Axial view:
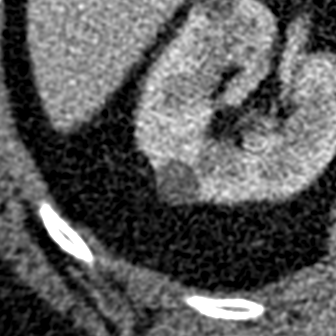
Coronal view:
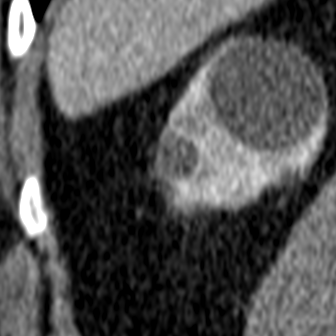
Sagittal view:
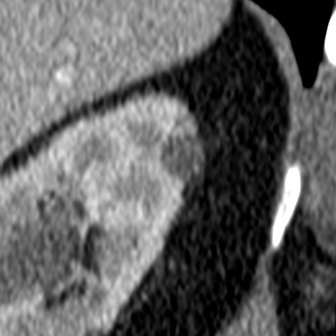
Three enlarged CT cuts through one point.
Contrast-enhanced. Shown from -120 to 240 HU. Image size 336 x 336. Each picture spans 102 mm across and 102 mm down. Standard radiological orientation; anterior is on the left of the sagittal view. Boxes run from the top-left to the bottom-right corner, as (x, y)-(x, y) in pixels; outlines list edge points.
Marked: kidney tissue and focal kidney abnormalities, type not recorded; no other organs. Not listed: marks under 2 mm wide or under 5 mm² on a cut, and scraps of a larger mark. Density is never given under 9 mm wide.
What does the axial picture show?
Right kidney tissue: outline (239, 0) (254, 0) (270, 16) (270, 26) (273, 30) (273, 43) (270, 48) (273, 53) (257, 67) (247, 67) (243, 70) (228, 70) (221, 77) (213, 99) (213, 116) (211, 118) (211, 135) (215, 142) (231, 140) (238, 144) (255, 132) (260, 132) (264, 129) (274, 129) (285, 118) (293, 105) (293, 96) (296, 91) (296, 84) (293, 79) (299, 67) (318, 54) (328, 54) (335, 60) (335, 153) (330, 159) (327, 167) (298, 196) (283, 201) (214, 201) (212, 199) (200, 199) (198, 172) (193, 165) (185, 160) (172, 160) (155, 170) (152, 168) (151, 161) (141, 144) (141, 133) (139, 131) (141, 97) (144, 93) (146, 76) (151, 71) (157, 57) (177, 35) (183, 23) (193, 11) (213, 26) (219, 26) (231, 17) (239, 4).
Focal abnormality of the right kidney, posterolateral part, 16 x 14 mm, at (152, 158)-(202, 206); mean about 15 HU, darker than the nearby kidney tissue (about 110 HU).
Right renal focal abnormality, at (193, 0)-(241, 28); partly outside the picture.
Focal abnormality of the right kidney, at (258, 153)-(288, 180); seen only at its margin on this cut.
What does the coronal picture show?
Right kidney tissue: outline (197, 69) (201, 69) (203, 72) (206, 93) (215, 107) (214, 119) (216, 123) (229, 133) (232, 140) (250, 150) (263, 151) (269, 155) (282, 155) (287, 153) (291, 147) (312, 135) (317, 127) (321, 127) (323, 129) (321, 143) (312, 165) (303, 172) (285, 172) (277, 179) (277, 184) (243, 206) (236, 206) (215, 216) (208, 215) (201, 210) (199, 210) (195, 214) (188, 214) (182, 203) (164, 181) (184, 180) (193, 175) (196, 170) (199, 156) (197, 147) (189, 137) (179, 136) (171, 132) (170, 126) (178, 103) (185, 95).
- Focal abnormality of the right kidney, lateral part, 15 x 15 mm, at (151, 130)-(202, 183).
- 42 x 35 mm focal abnormality of the right kidney, medial part, outline (235, 37) (256, 37) (264, 42) (285, 42) (292, 47) (300, 47) (316, 64) (324, 92) (324, 105) (317, 129) (312, 136) (293, 147) (285, 155) (269, 156) (261, 151) (250, 151) (230, 140) (228, 133) (214, 121) (215, 109) (206, 95) (200, 66) (201, 58) (209, 44) (228, 42).
- 7 x 3 mm focal abnormality of the right kidney, medial part, at (275, 168)-(302, 183).
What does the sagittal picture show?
Right kidney tissue: outline (140, 96) (164, 96) (178, 102) (190, 129) (178, 136) (168, 137) (160, 149) (161, 168) (168, 175) (176, 180) (185, 182) (185, 185) (156, 260) (144, 275) (122, 312) (97, 335) (0, 335) (0, 306) (19, 304) (36, 285) (54, 283) (61, 277) (58, 272) (75, 259) (80, 261) (80, 272) (82, 274) (93, 275) (97, 272) (101, 234) (100, 228) (81, 209) (77, 208) (73, 213) (78, 221) (79, 227) (77, 229) (72, 227) (54, 227) (50, 229) (23, 227) (0, 240) (0, 176) (24, 164) (58, 133) (68, 130) (83, 120) (cut off by the picture's edge).
- Focal abnormality of the right kidney, at (0, 225)-(81, 308); cut off by the picture's edge.
- 16 x 14 mm focal abnormality of the right kidney, posterior part, at (158, 129)-(206, 183).
The focal abnormality at (152, 158)-(202, 206) (axial), (151, 130)-(202, 183) (coronal) and (158, 129)-(206, 183) (sagittal) is one and the same: right kidney, posterolateral interpolar region, transverse 14 mm, AP 13 mm, craniocaudal 15 mm.